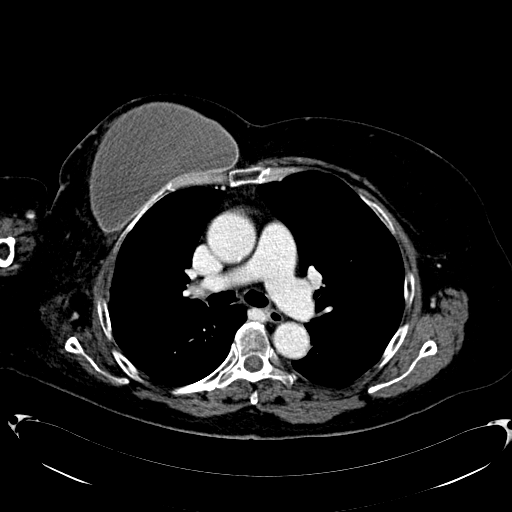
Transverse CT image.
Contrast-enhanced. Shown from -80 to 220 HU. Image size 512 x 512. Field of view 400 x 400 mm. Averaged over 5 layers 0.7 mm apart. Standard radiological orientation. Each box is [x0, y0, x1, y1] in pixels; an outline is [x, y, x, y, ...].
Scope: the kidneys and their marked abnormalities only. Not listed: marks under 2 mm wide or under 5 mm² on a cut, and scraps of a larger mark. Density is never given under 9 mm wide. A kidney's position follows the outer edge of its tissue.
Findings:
This slice is about 16 cm above the level of the kidneys and shows no kidney.